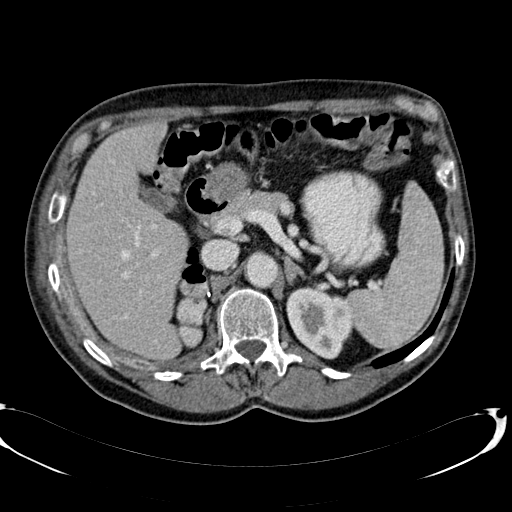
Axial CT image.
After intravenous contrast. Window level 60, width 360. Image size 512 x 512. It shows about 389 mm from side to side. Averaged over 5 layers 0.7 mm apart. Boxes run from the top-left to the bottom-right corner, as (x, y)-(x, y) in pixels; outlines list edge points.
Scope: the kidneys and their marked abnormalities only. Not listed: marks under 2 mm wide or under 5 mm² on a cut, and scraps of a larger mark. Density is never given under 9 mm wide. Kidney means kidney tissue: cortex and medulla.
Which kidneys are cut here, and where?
The right kidney is not seen on this cut. Left kidney tissue: (285, 286)-(354, 360), at the level of its upper third.
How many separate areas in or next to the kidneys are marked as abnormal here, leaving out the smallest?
One.
Left renal focal lesion, at (338, 310)-(345, 317); under 5 mm on this cut.